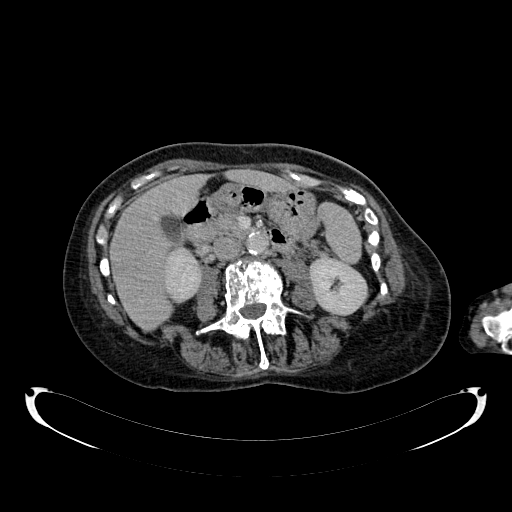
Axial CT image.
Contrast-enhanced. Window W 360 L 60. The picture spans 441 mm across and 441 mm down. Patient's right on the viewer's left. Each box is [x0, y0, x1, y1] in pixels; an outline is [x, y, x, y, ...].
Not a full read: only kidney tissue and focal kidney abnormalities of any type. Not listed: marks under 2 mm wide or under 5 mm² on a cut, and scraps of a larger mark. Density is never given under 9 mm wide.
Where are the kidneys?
Right kidney tissue: outline [179, 247, 187, 248, 192, 253, 196, 260, 198, 261, 202, 271, 202, 279, 199, 289, 193, 297, 182, 303, 175, 302, 170, 297, 163, 285, 163, 268, 166, 263, 166, 258, 173, 249]. Left kidney tissue: outline [320, 257, 333, 258, 341, 262, 344, 262, 359, 272, 366, 279, 368, 284, 369, 298, 357, 311, 351, 315, 338, 316, 329, 313, 319, 305, 314, 297, 309, 266, 315, 259, 319, 259], at the level of its lower third.
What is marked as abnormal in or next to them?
The left kidney shows no marked abnormality here.